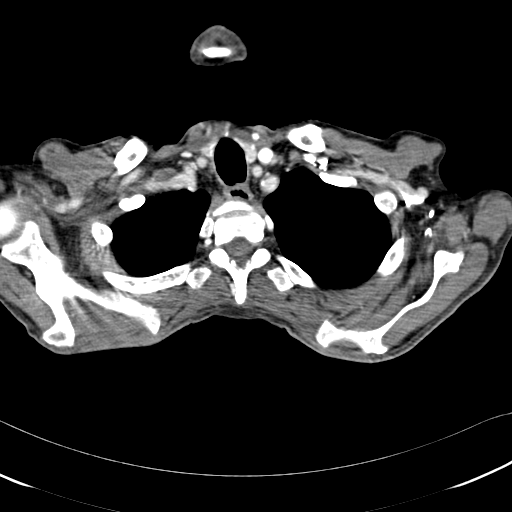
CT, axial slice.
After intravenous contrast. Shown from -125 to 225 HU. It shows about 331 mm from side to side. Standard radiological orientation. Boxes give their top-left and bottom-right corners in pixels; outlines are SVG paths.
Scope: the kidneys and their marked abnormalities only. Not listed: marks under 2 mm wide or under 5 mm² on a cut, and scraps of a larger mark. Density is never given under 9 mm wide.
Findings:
The slice lies above the level of the kidneys, by roughly 22 cm; no kidney tissue is cut.